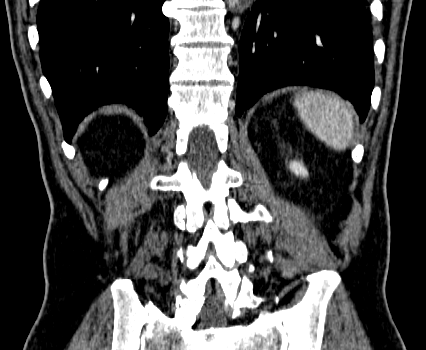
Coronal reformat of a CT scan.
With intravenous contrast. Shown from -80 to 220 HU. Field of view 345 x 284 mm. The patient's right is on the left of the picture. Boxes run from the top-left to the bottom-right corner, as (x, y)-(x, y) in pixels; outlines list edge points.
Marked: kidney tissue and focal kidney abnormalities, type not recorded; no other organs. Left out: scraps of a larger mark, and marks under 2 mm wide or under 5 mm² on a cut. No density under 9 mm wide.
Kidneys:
The right kidney is not seen on this cut. Left kidney (286, 155)-(311, 181).
No abnormality is recorded in the left kidney on this cut.